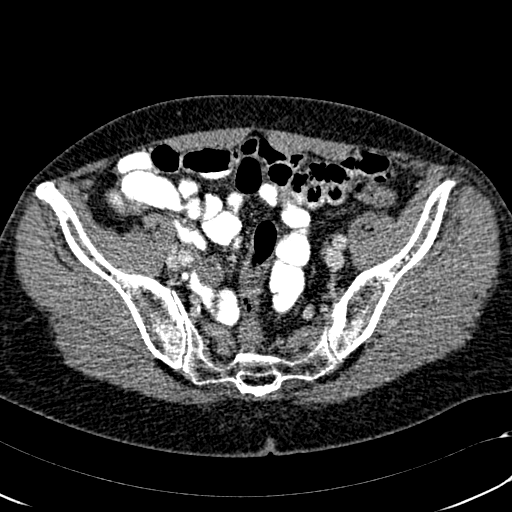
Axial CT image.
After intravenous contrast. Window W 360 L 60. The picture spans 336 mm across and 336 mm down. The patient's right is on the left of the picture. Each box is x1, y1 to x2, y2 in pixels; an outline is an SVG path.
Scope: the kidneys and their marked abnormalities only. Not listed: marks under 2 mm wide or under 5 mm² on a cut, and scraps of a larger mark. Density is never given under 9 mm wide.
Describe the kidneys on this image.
This slice is about 10 cm below the level of the kidneys and shows no kidney.